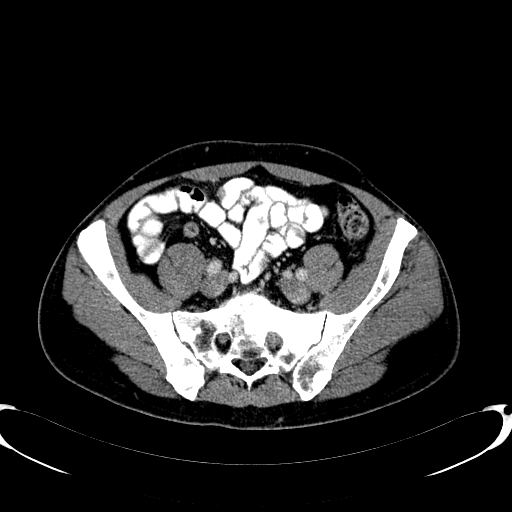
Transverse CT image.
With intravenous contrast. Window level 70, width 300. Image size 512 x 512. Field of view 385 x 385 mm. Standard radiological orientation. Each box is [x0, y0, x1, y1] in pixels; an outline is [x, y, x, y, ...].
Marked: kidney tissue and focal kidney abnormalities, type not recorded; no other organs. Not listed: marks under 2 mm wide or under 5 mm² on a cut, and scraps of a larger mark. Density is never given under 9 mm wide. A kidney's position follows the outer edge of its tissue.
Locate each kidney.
This slice is roughly 7 cm below the level of the kidneys and shows no kidney.
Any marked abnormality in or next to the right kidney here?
No.
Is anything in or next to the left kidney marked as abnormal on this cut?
No.